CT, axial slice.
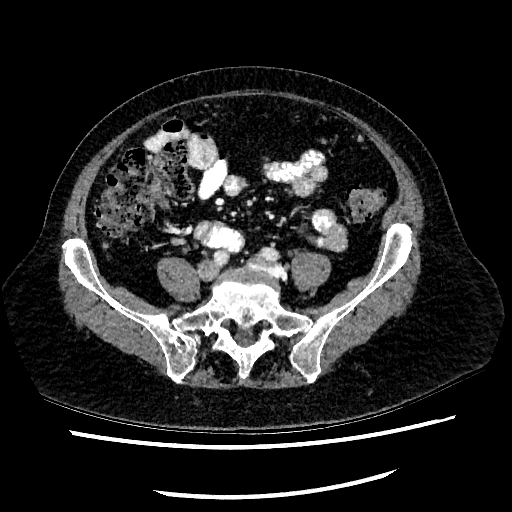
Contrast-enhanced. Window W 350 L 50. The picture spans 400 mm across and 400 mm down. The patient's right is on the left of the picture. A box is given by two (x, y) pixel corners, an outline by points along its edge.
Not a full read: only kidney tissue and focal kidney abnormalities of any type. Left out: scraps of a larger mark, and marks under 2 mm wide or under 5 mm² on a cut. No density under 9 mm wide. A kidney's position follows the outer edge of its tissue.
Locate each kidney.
No kidney is on this slice, which lies about 3 cm below the level of the kidneys.
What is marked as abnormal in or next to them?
None.